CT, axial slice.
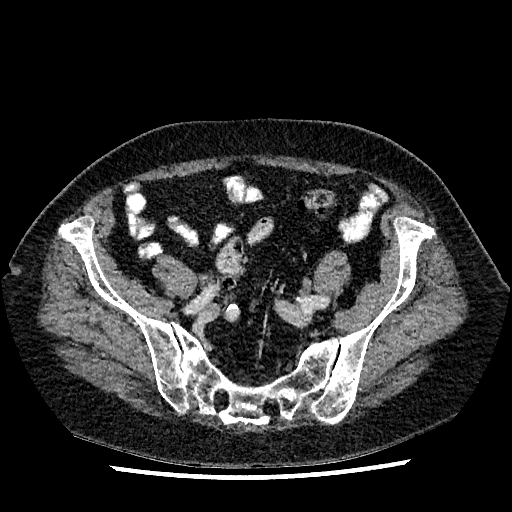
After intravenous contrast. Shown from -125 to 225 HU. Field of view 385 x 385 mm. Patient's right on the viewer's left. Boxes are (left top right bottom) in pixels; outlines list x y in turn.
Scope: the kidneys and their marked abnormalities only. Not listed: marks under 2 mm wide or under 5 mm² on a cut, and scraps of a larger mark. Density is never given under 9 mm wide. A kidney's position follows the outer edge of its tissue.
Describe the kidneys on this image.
The slice lies below the level of the kidneys, by roughly 9 cm; no kidney tissue is cut.